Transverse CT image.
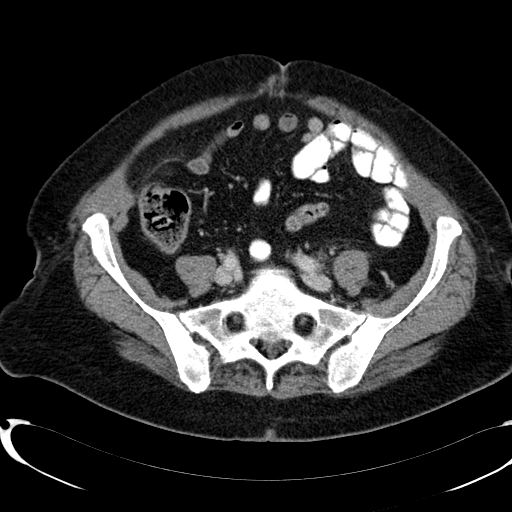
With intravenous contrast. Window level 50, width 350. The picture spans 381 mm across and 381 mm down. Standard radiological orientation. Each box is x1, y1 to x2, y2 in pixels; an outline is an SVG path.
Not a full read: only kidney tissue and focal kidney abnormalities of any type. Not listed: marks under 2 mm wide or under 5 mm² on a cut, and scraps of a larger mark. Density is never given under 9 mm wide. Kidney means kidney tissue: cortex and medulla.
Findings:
This slice is roughly 5 cm below the level of the kidneys and shows no kidney.